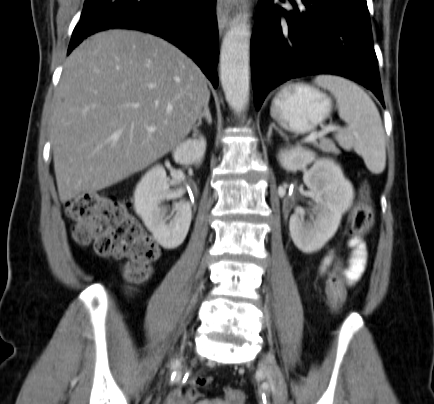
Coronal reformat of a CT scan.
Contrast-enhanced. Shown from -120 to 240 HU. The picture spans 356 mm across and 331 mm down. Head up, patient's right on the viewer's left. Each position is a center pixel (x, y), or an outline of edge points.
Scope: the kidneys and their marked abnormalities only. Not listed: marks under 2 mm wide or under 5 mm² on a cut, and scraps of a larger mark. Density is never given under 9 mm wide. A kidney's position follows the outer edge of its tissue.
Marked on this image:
Right kidney tissue: in two parts, outline (156, 166) (161, 166) (164, 168) (168, 179) (169, 194) (161, 202) (161, 204) (167, 215) (169, 217) (172, 214) (175, 210) (177, 203) (188, 202) (191, 207) (191, 221) (188, 233) (180, 245) (175, 249) (166, 249) (159, 244) (157, 239) (142, 221) (135, 209) (136, 188) (142, 177) (151, 168) and outline (194, 138) (201, 138) (204, 140) (205, 150) (202, 159) (198, 163) (195, 164) (181, 164) (174, 158) (176, 149) (185, 141). Left kidney tissue: outline (290, 148) (303, 148) (311, 152) (317, 159) (323, 158) (334, 161) (340, 166) (342, 172) (348, 181) (352, 184) (354, 190) (354, 199) (352, 205) (342, 217) (340, 225) (334, 236) (319, 251) (314, 253) (302, 252) (295, 245) (289, 230) (290, 217) (297, 214) (297, 208) (301, 207) (304, 209) (307, 209) (311, 201) (311, 199) (307, 193) (308, 189) (303, 180) (304, 169) (303, 168) (296, 172) (288, 172) (280, 164) (279, 154) (281, 151).
No focal abnormality is marked in either kidney on this image.